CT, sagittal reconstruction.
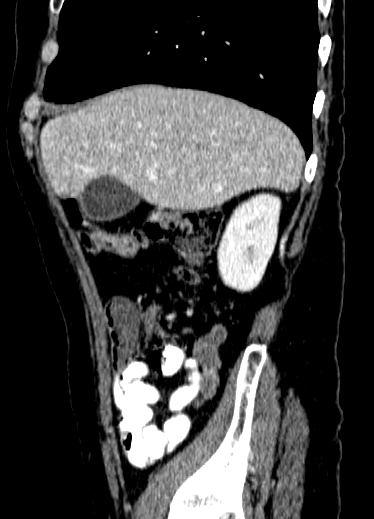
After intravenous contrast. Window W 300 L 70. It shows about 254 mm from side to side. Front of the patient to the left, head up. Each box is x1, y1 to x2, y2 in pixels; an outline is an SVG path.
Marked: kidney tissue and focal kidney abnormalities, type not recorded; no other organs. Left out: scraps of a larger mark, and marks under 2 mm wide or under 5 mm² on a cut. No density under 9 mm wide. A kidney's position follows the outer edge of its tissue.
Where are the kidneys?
Right kidney tissue: x1=216 y1=192 x2=283 y2=293.
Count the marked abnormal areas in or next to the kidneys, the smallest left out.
None.
No lesion is recorded in the right kidney on this cut.